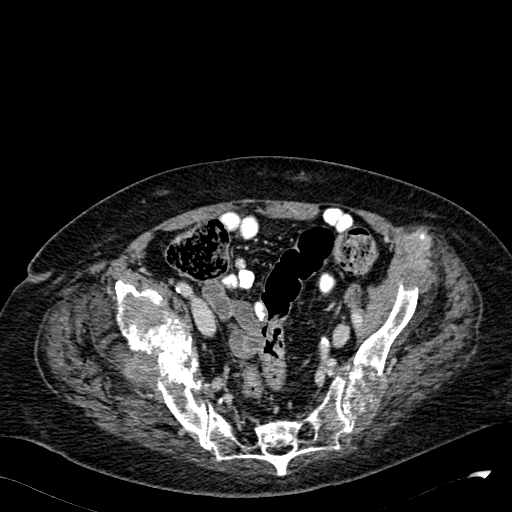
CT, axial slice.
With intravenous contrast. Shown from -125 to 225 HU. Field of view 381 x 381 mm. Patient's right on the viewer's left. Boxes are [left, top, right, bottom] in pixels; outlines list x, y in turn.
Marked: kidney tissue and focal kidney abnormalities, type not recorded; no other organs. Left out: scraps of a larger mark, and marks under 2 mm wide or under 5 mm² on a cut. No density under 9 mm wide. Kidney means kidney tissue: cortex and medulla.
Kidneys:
This slice is roughly 9 cm below the level of the kidneys and shows no kidney.